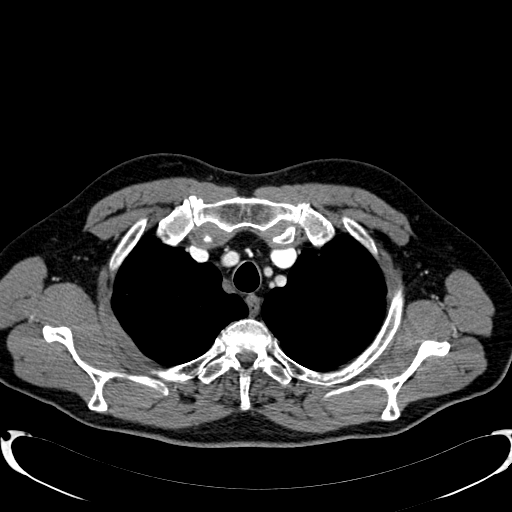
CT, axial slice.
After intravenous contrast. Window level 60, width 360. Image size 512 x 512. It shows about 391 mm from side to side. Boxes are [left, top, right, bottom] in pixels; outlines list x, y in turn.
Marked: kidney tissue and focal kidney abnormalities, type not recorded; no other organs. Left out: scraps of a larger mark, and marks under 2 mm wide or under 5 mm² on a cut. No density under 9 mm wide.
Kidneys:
No kidney is on this slice, which lies roughly 28 cm above the level of the kidney.